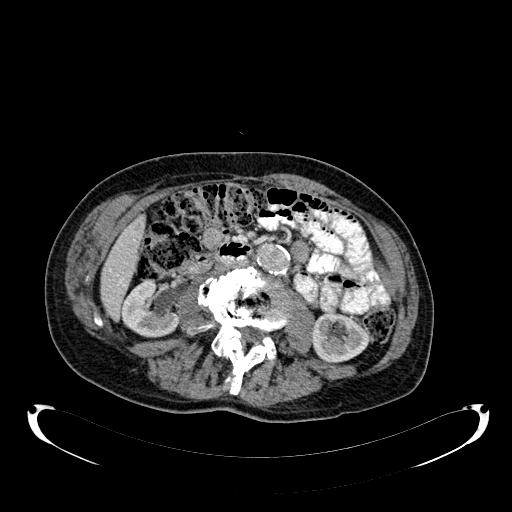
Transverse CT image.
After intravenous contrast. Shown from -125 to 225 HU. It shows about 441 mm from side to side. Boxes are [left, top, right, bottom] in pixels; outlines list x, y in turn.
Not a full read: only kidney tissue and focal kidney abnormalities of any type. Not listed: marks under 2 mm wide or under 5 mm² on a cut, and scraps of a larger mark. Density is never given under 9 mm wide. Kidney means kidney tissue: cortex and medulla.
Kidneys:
Right kidney tissue: outline [145, 280, 154, 280, 157, 284, 156, 291, 154, 292, 151, 298, 145, 303, 147, 308, 151, 312, 157, 312, 160, 315, 164, 315, 166, 312, 170, 311, 175, 313, 179, 317, 178, 326, 172, 333, 168, 334, 167, 336, 158, 338, 144, 337, 140, 336, 136, 332, 132, 331, 129, 327, 125, 326, 122, 317, 123, 303, 127, 299, 131, 291]; the slice crosses its interpolar region. Left kidney tissue: outline [325, 313, 338, 313, 340, 315, 345, 315, 351, 317, 357, 323, 360, 324, 368, 334, 370, 334, 369, 344, 365, 351, 355, 356, 354, 358, 344, 362, 333, 363, 326, 362, 320, 359, 312, 346, 312, 338, 317, 319, 320, 316, 324, 315], cut through its lower pole.
The left kidney shows no marked focal lesion here.